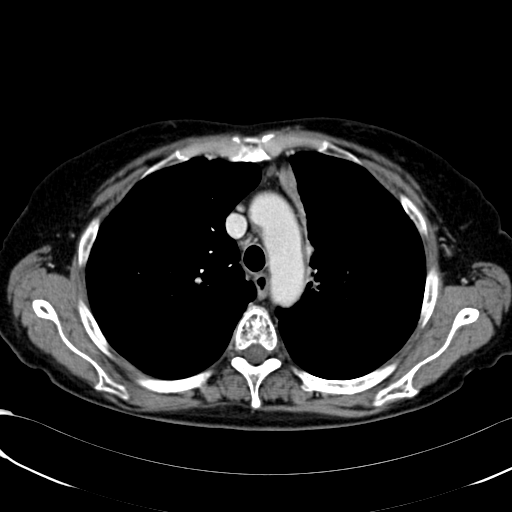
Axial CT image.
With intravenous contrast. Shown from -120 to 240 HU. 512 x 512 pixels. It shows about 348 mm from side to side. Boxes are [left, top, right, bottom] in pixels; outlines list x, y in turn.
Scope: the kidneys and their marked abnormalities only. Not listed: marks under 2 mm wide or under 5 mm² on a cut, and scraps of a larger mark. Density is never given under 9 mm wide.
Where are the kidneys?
No kidney is on this slice, which lies about 20 cm above the level of the kidneys.
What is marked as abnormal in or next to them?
None.